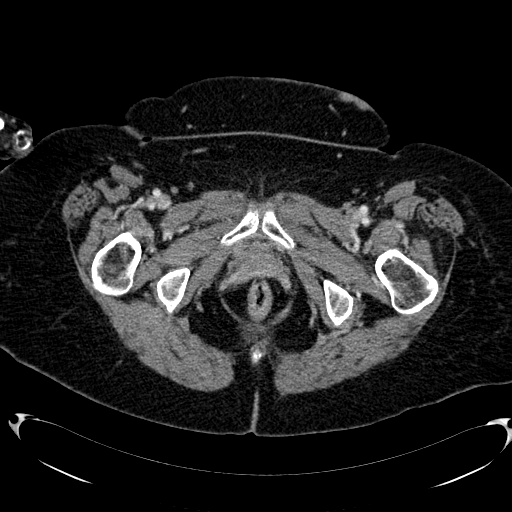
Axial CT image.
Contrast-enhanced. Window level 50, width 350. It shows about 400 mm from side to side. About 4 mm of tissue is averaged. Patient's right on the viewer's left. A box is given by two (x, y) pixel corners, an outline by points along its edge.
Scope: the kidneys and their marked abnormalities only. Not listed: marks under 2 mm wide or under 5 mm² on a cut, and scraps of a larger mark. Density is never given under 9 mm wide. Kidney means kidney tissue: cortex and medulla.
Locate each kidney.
This slice is roughly 16 cm below the level of the kidneys and shows no kidney.
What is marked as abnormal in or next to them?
None.